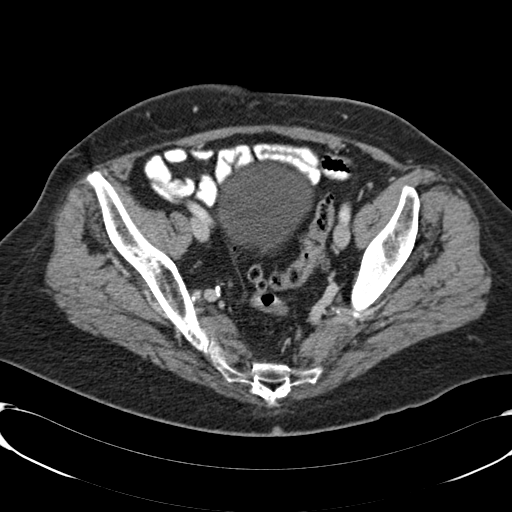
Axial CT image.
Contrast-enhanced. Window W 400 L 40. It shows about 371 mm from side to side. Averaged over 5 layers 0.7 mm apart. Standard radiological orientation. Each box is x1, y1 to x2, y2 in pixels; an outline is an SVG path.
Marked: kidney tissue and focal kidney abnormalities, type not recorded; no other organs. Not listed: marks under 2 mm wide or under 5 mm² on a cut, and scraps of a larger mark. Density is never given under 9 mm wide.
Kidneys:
No kidney is on this slice, which lies roughly 11 cm below the level of the kidneys.